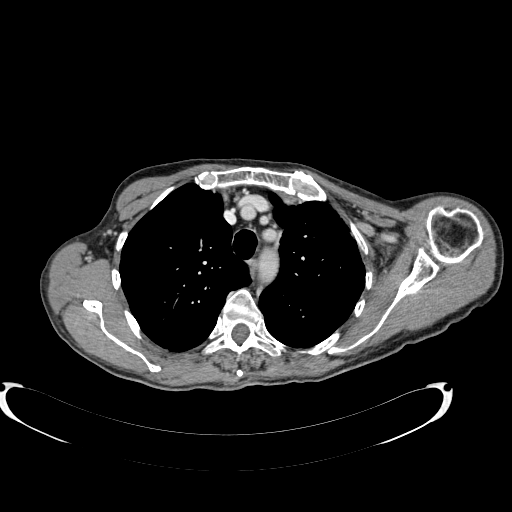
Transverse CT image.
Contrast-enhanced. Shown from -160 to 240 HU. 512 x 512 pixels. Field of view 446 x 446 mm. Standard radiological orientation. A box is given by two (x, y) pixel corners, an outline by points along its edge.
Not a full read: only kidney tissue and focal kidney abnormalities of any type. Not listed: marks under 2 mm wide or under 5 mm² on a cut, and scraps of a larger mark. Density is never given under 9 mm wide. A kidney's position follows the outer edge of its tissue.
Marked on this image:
No kidney is on this slice, which lies roughly 23 cm above the level of the kidneys.